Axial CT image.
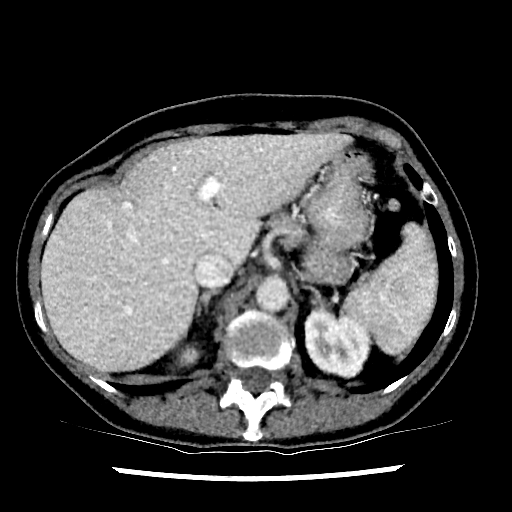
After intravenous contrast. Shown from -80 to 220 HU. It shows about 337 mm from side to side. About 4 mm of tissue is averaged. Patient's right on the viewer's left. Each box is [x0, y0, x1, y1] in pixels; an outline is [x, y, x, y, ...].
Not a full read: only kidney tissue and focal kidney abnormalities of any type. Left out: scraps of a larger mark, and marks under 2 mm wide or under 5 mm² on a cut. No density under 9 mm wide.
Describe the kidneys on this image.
Right kidney tissue: [177, 347, 200, 367]. Left kidney tissue: outline [313, 311, 325, 311, 326, 313, 330, 313, 337, 321, 341, 321, 345, 318, 354, 319, 366, 328, 369, 336, 369, 352, 368, 357, 366, 358, 365, 363, 363, 364, 362, 371, 359, 374, 349, 378, 340, 377, 339, 375, 330, 374, 329, 372, 322, 371, 311, 360, 307, 349, 307, 337, 305, 336, 305, 325, 307, 324, 308, 318, 310, 317], at the level of its upper pole.
No focal abnormality is marked in either kidney on this image.